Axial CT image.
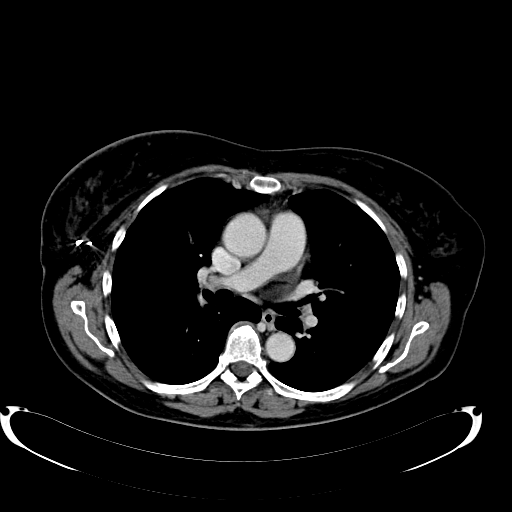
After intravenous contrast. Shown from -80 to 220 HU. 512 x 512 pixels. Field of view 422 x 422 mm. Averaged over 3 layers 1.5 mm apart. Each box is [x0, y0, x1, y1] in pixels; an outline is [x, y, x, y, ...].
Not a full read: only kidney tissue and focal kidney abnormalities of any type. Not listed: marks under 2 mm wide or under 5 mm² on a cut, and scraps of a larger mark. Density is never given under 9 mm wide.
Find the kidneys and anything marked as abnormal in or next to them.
The slice lies above the level of the kidneys, by about 13 cm; no kidney tissue is cut.